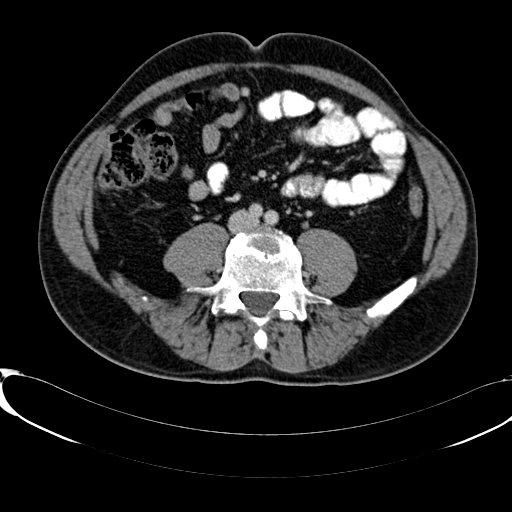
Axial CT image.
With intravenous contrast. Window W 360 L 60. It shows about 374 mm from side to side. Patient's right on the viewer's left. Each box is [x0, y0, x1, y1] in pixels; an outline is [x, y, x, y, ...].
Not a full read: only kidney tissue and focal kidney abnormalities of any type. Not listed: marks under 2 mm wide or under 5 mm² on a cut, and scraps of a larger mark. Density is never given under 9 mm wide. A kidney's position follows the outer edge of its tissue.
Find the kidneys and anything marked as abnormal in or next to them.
This slice is about 4 cm below the level of the kidneys and shows no kidney.